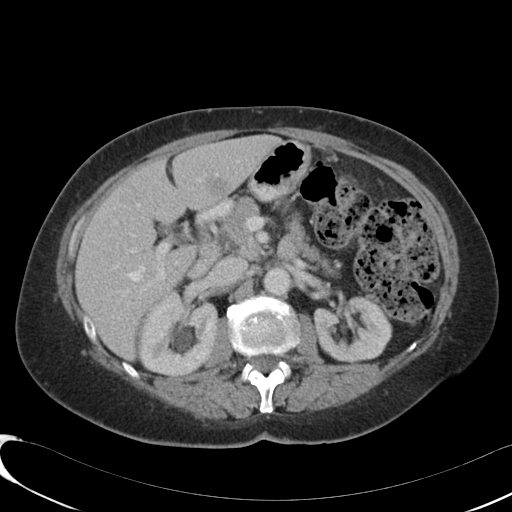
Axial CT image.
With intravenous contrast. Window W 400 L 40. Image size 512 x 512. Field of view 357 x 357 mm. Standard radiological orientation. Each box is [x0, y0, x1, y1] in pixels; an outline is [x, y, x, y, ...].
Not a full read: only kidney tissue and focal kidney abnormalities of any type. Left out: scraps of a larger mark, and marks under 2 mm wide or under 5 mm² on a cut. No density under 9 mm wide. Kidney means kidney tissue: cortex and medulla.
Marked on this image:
Right kidney [137, 291, 219, 377]. Left kidney [312, 296, 394, 363].
No focal abnormality is recorded in either kidney on this cut.